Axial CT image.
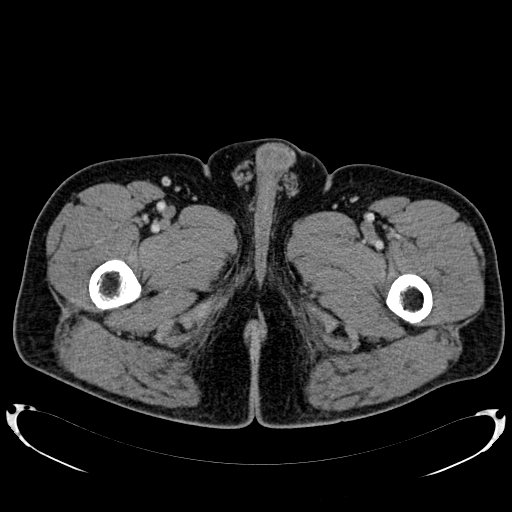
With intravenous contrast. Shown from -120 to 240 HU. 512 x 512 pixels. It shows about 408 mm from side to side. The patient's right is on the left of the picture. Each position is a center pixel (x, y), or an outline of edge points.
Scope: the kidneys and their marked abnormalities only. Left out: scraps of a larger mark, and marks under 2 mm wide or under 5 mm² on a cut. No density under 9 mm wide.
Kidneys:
No kidney is on this slice, which lies about 22 cm below the level of the kidneys.